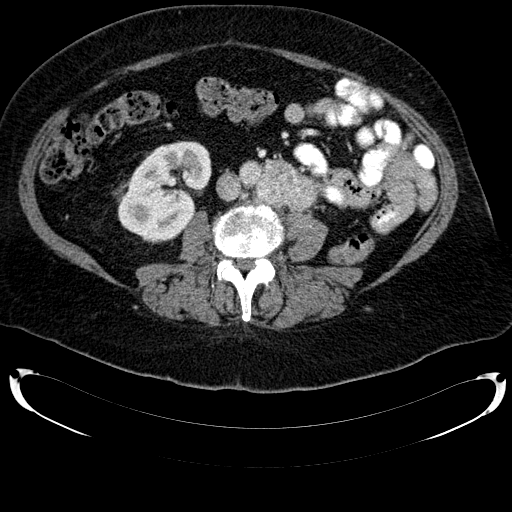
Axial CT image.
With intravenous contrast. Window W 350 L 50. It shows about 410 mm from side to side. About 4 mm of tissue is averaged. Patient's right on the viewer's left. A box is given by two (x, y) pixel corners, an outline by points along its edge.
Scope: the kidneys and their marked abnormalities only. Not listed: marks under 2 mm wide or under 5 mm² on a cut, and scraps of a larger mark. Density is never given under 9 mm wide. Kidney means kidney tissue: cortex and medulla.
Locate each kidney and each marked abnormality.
Right kidney (118, 141)-(213, 242). The left renal fossa holds no kidney.
No focal abnormality is marked in the right kidney on this image.